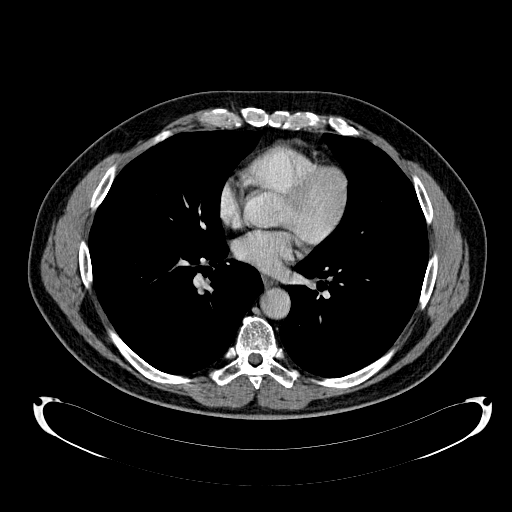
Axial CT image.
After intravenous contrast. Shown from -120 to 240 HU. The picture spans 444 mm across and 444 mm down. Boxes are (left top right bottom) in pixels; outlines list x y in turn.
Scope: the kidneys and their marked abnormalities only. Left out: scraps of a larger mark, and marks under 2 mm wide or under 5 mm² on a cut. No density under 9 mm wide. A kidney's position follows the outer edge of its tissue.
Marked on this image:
The slice lies above the level of the kidneys, by about 14 cm; no kidney tissue is cut.